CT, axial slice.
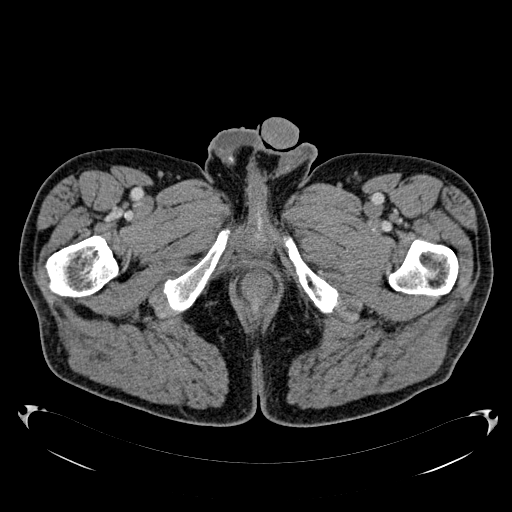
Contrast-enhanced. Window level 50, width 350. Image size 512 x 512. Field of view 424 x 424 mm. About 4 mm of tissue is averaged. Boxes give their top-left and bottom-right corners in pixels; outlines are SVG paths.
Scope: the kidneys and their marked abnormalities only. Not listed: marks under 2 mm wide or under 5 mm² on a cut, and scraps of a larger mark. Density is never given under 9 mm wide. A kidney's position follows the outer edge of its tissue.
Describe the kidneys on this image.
The slice lies below the level of the kidney, by about 25 cm; no kidney tissue is cut.